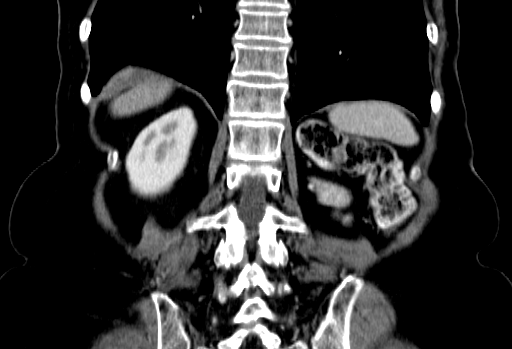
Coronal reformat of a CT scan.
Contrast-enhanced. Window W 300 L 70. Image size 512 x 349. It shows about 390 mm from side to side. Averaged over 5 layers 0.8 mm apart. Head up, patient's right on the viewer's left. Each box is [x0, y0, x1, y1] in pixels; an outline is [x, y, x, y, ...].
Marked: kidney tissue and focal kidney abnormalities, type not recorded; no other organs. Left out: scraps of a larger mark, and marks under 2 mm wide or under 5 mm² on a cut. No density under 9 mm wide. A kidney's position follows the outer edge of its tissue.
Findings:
Right kidney tissue: [124, 105, 198, 197]. No left kidney on this image.
The right kidney shows no marked lesion here.